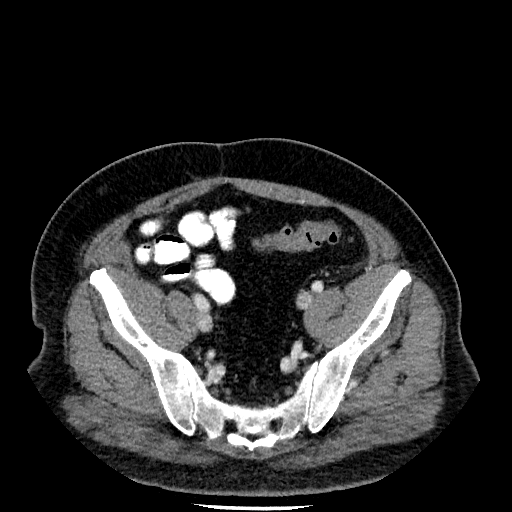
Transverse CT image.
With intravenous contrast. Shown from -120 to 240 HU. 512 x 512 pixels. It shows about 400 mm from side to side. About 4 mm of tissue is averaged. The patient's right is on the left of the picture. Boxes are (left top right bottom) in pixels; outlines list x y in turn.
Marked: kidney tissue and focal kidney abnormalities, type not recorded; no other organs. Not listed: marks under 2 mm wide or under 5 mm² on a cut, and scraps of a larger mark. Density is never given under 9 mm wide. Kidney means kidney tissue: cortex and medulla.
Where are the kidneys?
This slice is roughly 9 cm below the level of the kidney and shows no kidney.
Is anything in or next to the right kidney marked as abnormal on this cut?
No.
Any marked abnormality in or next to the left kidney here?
No.